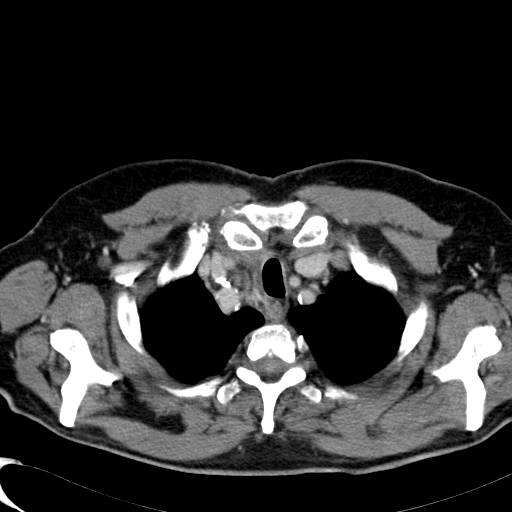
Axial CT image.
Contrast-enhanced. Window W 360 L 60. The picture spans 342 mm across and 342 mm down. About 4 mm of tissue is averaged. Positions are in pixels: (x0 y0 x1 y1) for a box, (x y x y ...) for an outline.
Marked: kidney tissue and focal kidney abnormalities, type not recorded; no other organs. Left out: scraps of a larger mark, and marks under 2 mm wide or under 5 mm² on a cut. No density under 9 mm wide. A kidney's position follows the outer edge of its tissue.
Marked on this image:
No kidney is on this slice, which lies about 25 cm above the level of the kidneys.